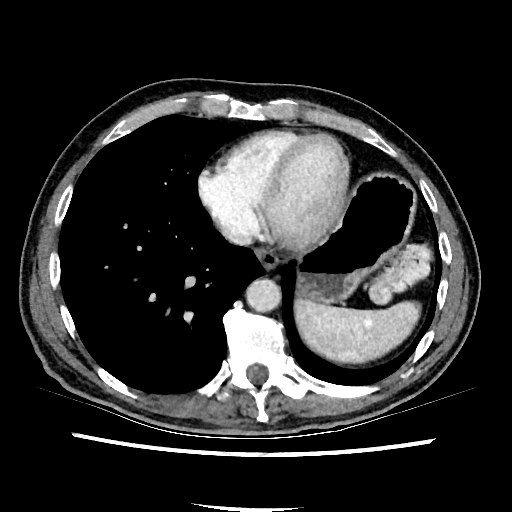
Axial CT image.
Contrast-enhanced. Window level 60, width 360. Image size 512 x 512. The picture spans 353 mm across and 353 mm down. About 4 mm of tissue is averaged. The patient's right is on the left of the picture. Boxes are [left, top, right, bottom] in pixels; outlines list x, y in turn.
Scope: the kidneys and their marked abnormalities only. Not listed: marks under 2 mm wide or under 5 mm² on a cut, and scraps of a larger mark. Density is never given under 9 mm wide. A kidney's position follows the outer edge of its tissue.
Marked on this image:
No kidney is on this slice, which lies about 4 cm above the level of the kidneys.